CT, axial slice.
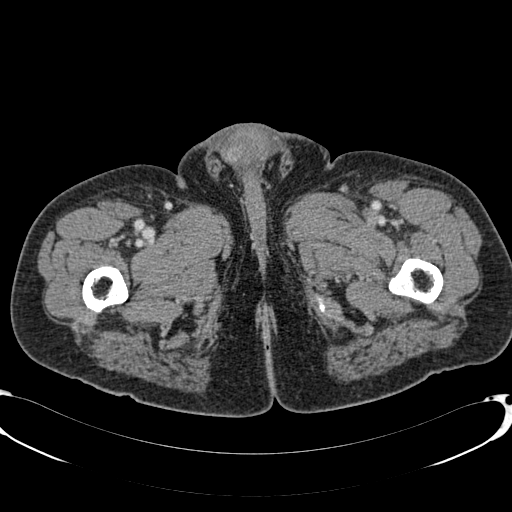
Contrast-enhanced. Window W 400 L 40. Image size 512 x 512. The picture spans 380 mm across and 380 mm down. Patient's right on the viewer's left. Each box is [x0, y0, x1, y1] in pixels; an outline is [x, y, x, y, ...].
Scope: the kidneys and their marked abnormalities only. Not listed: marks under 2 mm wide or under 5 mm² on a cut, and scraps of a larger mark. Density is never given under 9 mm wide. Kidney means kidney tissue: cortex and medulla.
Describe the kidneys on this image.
No kidney is on this slice, which lies roughly 25 cm below the level of the kidneys.